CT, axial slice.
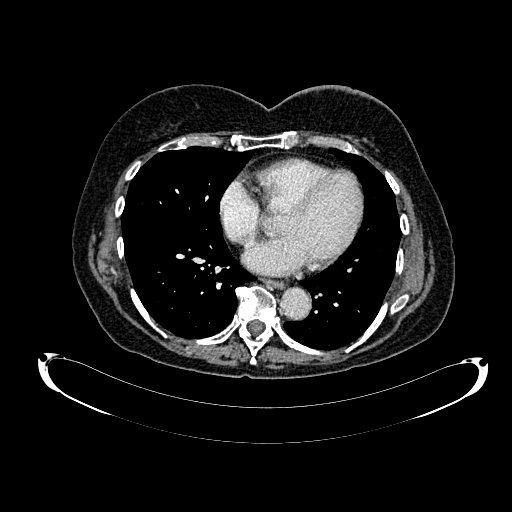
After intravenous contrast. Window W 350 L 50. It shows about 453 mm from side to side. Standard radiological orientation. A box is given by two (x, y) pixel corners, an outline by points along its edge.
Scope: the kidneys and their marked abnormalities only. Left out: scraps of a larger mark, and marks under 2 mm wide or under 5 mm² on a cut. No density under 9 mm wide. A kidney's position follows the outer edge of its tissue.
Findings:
This slice is about 10 cm above the level of the kidneys and shows no kidney.